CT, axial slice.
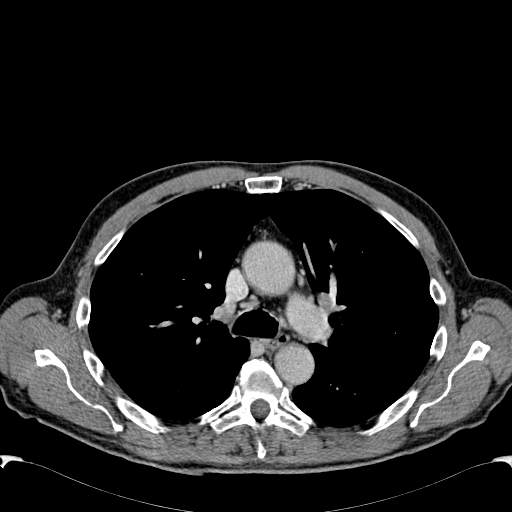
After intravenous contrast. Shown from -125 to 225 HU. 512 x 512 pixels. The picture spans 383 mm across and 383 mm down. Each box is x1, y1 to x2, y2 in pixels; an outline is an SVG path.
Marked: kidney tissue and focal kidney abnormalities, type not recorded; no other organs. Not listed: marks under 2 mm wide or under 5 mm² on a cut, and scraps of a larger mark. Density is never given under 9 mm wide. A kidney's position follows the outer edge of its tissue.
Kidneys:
This slice is about 16 cm above the level of the kidneys and shows no kidney.